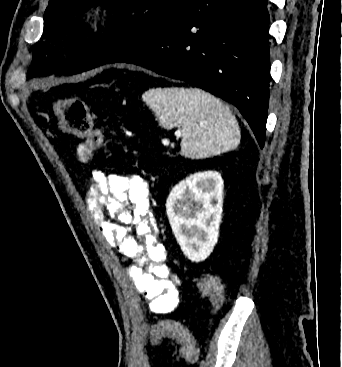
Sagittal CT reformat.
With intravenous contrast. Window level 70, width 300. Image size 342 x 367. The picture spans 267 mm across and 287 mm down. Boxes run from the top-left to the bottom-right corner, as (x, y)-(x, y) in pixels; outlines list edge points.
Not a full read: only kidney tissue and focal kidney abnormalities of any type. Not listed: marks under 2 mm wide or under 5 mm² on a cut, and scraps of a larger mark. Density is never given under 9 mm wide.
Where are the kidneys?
Left kidney (164, 168)-(227, 263).
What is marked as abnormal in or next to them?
The left kidney shows no marked focal lesion here.